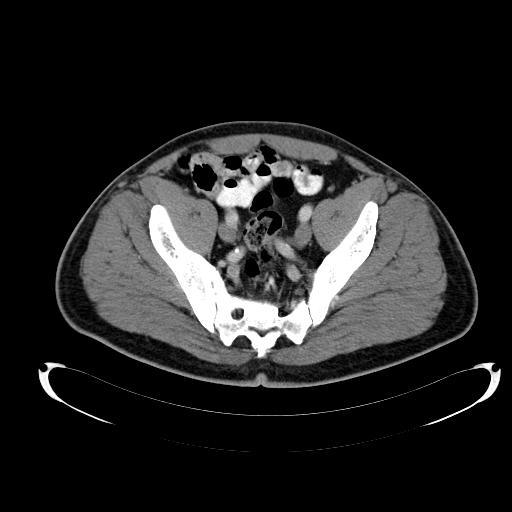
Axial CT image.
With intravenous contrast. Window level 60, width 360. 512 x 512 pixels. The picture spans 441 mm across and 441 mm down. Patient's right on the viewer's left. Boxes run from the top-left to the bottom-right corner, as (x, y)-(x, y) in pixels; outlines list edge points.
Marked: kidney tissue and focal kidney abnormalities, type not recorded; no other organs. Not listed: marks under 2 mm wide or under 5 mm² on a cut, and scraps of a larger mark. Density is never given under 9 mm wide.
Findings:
The slice lies below the level of the kidneys, by roughly 11 cm; no kidney tissue is cut.